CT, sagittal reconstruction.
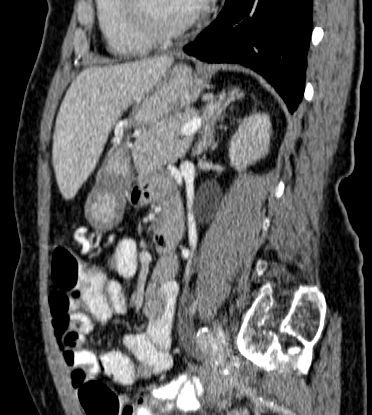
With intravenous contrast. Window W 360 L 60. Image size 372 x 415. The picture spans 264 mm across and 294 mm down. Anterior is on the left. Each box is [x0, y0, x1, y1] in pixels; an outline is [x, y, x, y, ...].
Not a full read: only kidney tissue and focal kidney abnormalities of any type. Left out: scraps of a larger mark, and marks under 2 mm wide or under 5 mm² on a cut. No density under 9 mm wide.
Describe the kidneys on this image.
Left kidney [226, 112, 272, 169].
No abnormality is recorded in the left kidney on this cut.